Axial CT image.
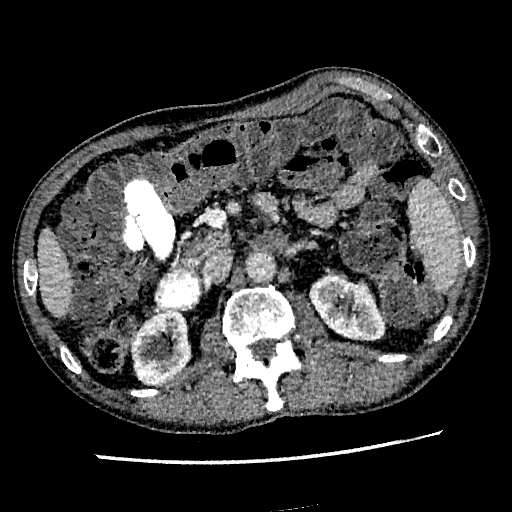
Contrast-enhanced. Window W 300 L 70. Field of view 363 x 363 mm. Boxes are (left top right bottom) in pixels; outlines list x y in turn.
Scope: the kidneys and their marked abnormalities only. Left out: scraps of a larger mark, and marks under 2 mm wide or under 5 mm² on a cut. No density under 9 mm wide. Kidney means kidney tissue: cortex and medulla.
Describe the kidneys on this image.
Right kidney tissue: outline (166 310 178 311 177 312 184 319 187 330 187 341 190 345 190 358 185 366 172 378 160 384 145 384 146 383 141 380 139 375 135 371 133 372 132 343 142 327 147 322 153 317 157 316 159 313 164 313 168 311). Left kidney tissue: outline (327 275 339 275 342 278 347 279 349 282 353 282 356 285 365 285 365 287 371 293 375 305 377 306 379 312 381 313 382 318 384 319 385 331 381 339 354 340 350 339 349 337 341 336 340 334 336 333 331 329 329 326 327 326 322 317 317 312 312 300 309 298 309 291 312 289 312 286 319 279); the slice crosses its upper third.
Lesion of the right kidney, 25 mm, at (137 334 172 365); attenuation near 20 HU, darker than the nearby kidney tissue (about 135 HU).
No lesion is recorded in the left kidney on this cut.